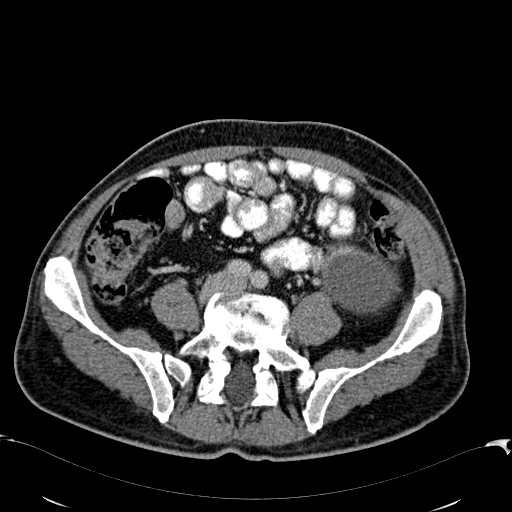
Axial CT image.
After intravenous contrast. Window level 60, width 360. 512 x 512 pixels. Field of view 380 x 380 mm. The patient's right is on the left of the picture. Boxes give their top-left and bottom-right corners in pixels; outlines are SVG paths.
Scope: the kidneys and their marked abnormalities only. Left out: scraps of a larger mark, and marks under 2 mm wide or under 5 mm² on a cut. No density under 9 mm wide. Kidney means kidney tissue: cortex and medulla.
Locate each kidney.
No right kidney on this image. Left kidney x1=330 y1=243 x2=363 y2=256.
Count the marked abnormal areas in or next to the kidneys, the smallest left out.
One.
- The left kidney has a lesion of 54 x 44 mm, outline M353 250H362L370 253L381 260L387 266L392 274V294L388 303L381 309L375 311H357L348 309L333 298L327 287L325 268L330 257L334 254L345 253Z; about 25 HU inside, lower than the kidney tissue beside it (about 55 HU).